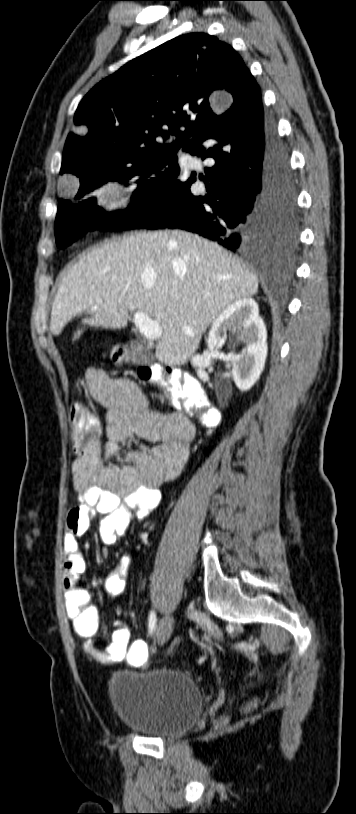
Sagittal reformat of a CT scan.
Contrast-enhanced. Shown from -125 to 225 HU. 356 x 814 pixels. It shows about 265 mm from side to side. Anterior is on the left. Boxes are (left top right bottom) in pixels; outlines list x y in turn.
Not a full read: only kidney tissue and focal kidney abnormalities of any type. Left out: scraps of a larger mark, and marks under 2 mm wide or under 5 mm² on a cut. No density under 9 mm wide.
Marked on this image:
Right kidney tissue: (204 295 270 393).
No lesion is recorded in the right kidney on this cut.